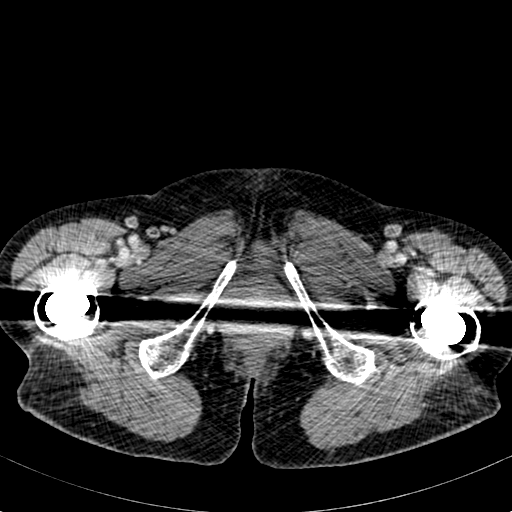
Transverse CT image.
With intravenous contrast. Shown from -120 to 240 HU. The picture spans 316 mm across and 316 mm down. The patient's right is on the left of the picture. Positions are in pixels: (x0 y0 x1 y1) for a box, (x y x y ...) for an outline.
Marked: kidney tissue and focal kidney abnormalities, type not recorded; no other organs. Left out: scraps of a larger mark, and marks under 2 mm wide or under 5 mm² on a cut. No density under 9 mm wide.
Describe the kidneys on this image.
This slice is roughly 22 cm below the level of the kidneys and shows no kidney.